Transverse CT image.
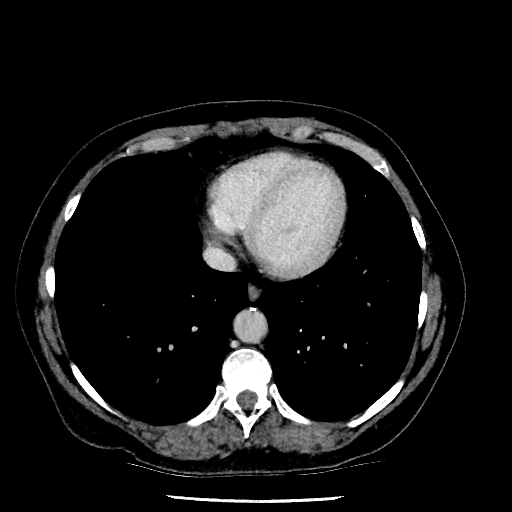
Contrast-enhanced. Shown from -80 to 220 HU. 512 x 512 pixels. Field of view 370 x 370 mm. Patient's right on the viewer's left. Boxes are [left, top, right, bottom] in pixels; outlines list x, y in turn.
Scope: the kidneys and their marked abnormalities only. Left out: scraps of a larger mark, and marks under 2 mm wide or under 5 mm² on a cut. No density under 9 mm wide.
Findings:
No kidney is on this slice, which lies roughly 7 cm above the level of the kidneys.